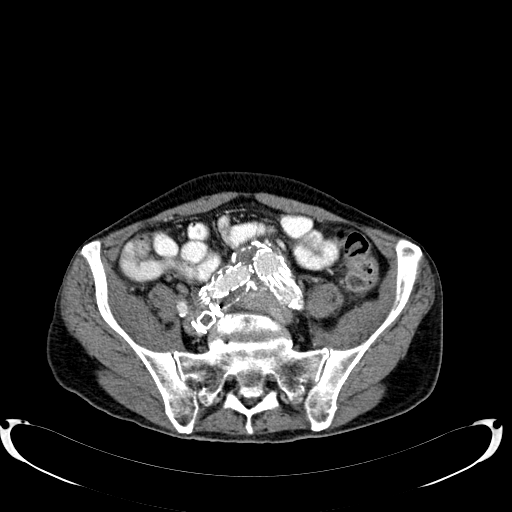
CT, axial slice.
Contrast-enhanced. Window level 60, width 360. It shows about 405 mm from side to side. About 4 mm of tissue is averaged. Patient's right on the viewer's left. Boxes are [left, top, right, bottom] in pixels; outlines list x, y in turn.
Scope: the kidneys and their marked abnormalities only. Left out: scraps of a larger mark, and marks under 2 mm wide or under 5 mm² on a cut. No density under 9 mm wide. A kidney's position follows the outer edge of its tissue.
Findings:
This slice is roughly 6 cm below the level of the kidney and shows no kidney.